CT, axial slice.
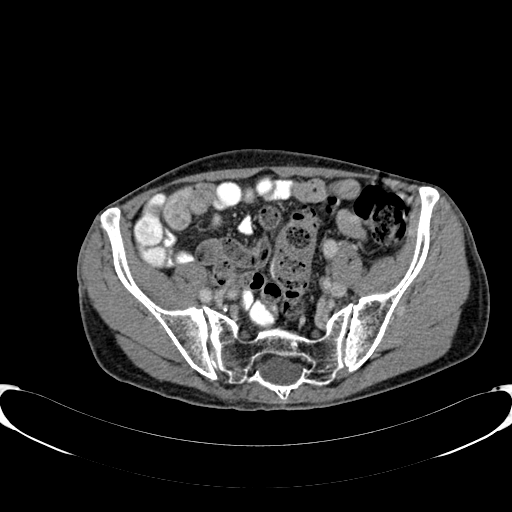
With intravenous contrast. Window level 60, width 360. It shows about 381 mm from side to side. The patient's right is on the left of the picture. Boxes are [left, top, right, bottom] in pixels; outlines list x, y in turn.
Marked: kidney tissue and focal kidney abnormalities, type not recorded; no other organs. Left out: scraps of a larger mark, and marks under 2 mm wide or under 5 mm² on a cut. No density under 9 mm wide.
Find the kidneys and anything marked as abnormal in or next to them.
The slice lies below the level of the kidneys, by roughly 6 cm; no kidney tissue is cut.